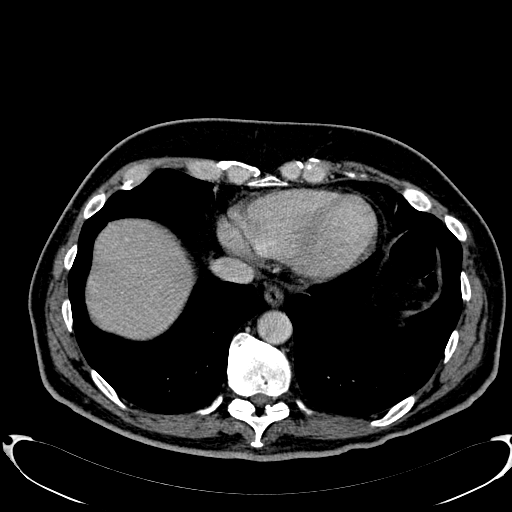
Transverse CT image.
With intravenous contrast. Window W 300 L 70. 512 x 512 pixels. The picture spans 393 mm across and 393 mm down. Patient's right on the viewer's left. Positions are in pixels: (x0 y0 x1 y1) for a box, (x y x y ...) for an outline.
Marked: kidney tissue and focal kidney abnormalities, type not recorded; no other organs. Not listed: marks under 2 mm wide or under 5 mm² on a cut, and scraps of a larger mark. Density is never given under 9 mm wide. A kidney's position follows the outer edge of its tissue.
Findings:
This slice is roughly 7 cm above the level of the kidneys and shows no kidney.